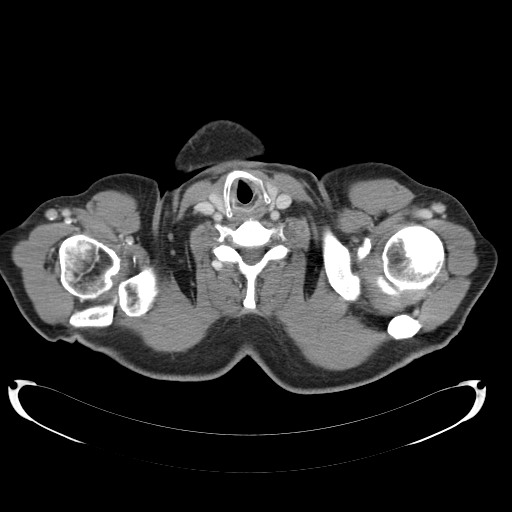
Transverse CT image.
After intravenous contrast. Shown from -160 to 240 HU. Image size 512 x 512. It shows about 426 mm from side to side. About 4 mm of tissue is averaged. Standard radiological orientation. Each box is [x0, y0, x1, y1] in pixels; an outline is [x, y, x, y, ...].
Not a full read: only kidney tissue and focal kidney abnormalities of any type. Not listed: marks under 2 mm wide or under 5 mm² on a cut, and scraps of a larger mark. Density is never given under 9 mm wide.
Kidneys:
The slice lies above the level of the kidneys, by roughly 30 cm; no kidney tissue is cut.